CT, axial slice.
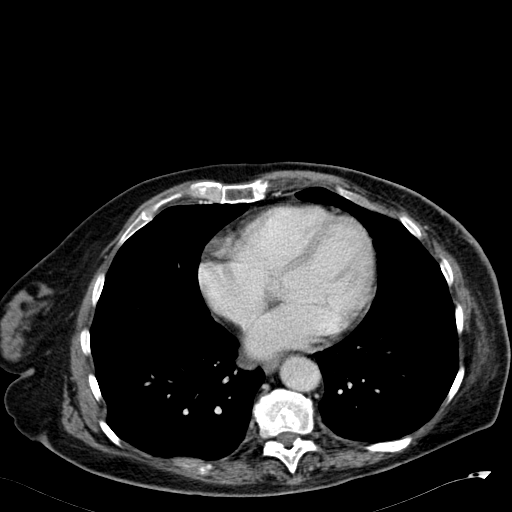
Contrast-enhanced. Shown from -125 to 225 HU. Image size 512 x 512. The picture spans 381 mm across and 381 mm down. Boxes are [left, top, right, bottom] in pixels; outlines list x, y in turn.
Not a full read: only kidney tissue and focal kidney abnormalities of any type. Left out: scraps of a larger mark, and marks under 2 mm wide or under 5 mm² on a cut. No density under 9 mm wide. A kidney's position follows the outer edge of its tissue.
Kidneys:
The slice lies above the level of the kidneys, by about 6 cm; no kidney tissue is cut.